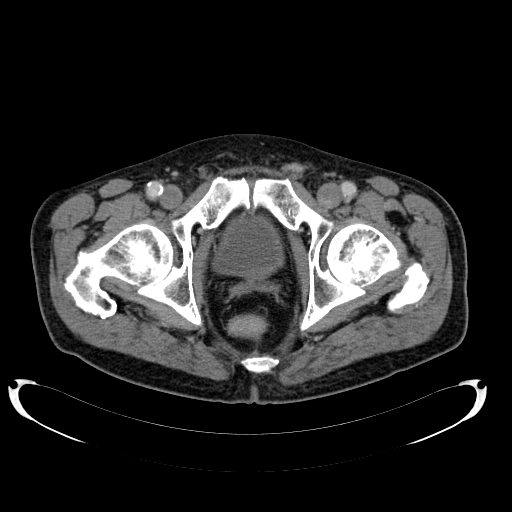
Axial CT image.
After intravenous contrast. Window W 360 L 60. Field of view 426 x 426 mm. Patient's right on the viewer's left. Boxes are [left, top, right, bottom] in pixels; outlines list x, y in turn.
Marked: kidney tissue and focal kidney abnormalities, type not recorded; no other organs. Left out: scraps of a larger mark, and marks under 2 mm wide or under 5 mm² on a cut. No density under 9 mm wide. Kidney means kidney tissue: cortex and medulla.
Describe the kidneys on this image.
This slice is about 17 cm below the level of the kidneys and shows no kidney.